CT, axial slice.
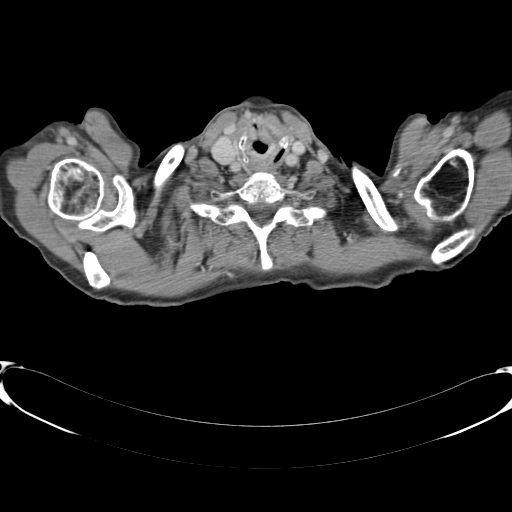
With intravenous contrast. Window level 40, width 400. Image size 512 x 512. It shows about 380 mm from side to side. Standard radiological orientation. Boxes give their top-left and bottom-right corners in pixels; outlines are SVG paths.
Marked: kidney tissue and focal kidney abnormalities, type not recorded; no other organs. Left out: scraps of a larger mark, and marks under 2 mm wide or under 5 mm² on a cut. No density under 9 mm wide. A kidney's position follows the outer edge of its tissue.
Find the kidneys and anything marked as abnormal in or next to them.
The slice lies above the level of the kidneys, by roughly 24 cm; no kidney tissue is cut.